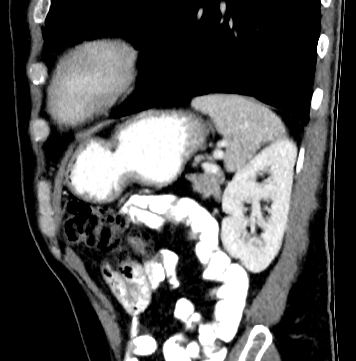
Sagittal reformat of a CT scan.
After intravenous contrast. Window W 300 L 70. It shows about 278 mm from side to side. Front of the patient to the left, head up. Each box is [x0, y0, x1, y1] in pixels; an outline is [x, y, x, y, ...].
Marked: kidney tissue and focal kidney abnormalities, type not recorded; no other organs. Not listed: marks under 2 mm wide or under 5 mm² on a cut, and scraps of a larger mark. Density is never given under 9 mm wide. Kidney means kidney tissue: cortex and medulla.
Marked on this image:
Left kidney tissue: [218, 140, 299, 275].
No focal abnormality is recorded in the left kidney on this cut.